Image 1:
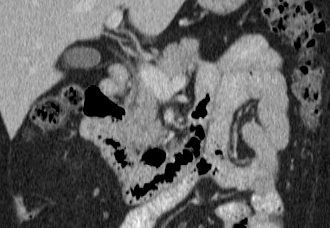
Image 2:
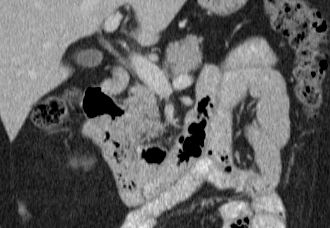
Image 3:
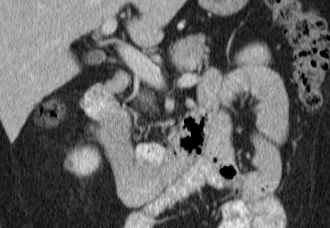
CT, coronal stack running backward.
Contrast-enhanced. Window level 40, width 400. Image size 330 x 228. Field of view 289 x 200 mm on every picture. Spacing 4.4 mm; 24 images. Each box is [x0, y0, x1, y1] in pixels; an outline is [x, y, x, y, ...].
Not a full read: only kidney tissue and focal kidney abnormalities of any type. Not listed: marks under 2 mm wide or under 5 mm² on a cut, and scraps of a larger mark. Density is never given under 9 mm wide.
Right kidney: first seen on image 3. An abnormality on the right continues beyond image 3.
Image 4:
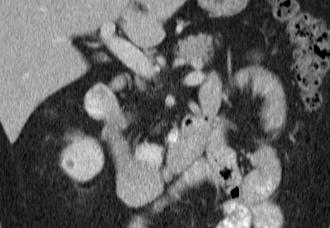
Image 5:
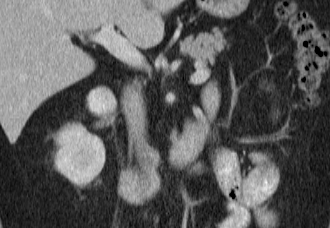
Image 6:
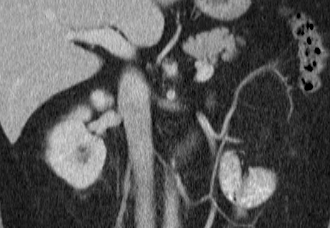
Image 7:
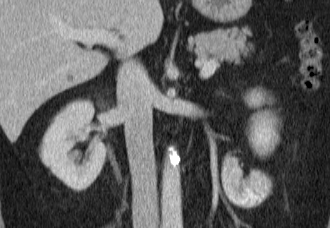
Left kidney: first seen on image 7. On image 4, right kidney [60, 133, 105, 184]. Abnormality of the right kidney, anterior lower pole, 10 by 9 mm, seen from image 2 to 4; on image 3 it is at [63, 158, 76, 169].
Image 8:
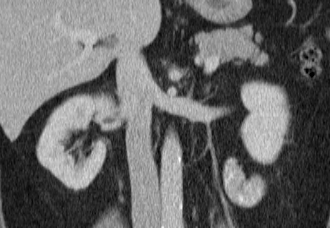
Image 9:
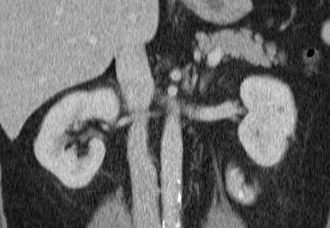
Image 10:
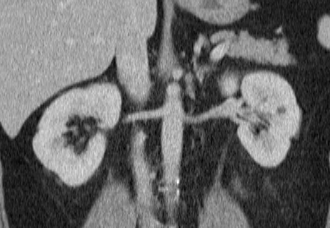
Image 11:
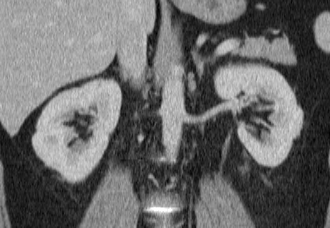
On image 8, right kidney [36, 93, 117, 192] and left kidney [239, 79, 291, 164]. Abnormality of the left kidney, anterolateral part, at the junction of the lower pole and mid portion, 9 by 8 mm, on images 9 to 10, widest on image 10 at [276, 104, 287, 116].
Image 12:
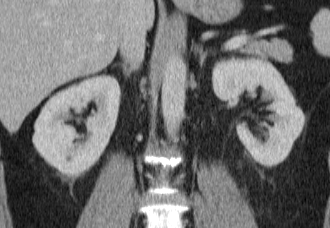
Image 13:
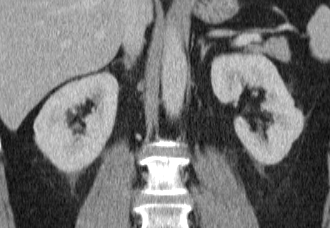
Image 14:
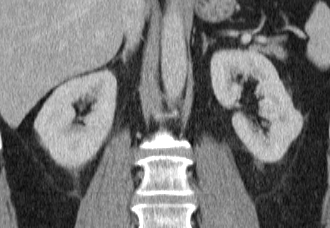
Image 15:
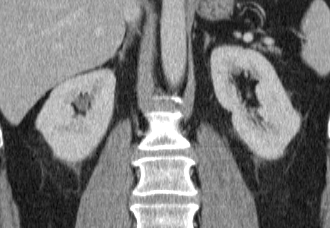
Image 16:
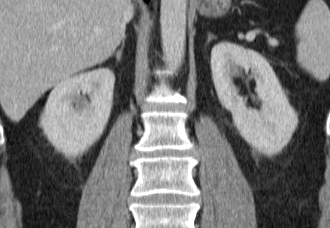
On image 16, right kidney [38, 64, 116, 158] and left kidney [209, 40, 300, 155]. Abnormality of the right kidney, posterior part, at the junction of the lower pole and mid portion, 7 by 6 mm, on image 12 at [64, 155, 73, 163].
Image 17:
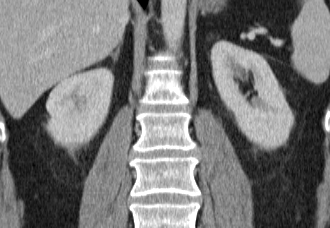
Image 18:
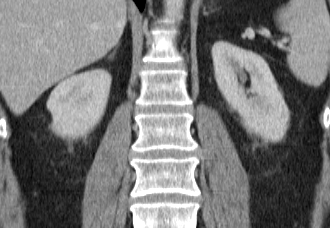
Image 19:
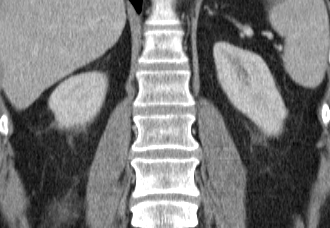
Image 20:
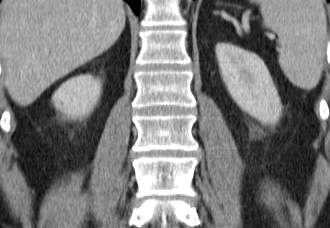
On image 20, right kidney [52, 73, 101, 120] and left kidney [214, 41, 281, 126]. Images 17 to 20: no abnormality recorded.
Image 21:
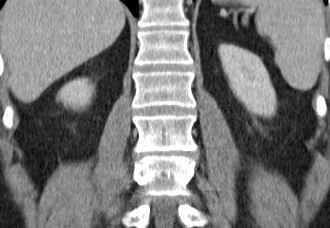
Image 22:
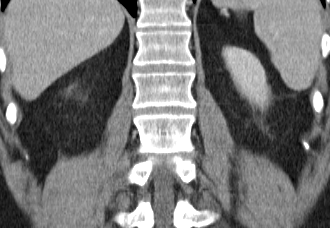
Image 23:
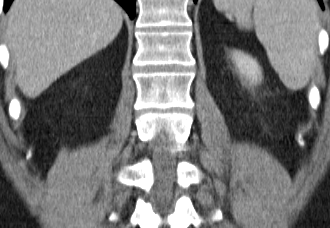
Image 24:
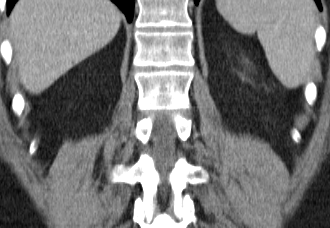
Image 23: left kidney [230, 48, 264, 86]. No abnormality is marked on images 21 to 24. Right kidney: last seen on image 21. The left kidney ends on image 23.
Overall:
Right kidney: about 12 cm long, about 210 mL of kidney tissue, two marked abnormalities seen on these images.
The left kidney measures about 12.5 cm from pole to pole (tissue volume about 210 mL), with one marked abnormality seen on these images.